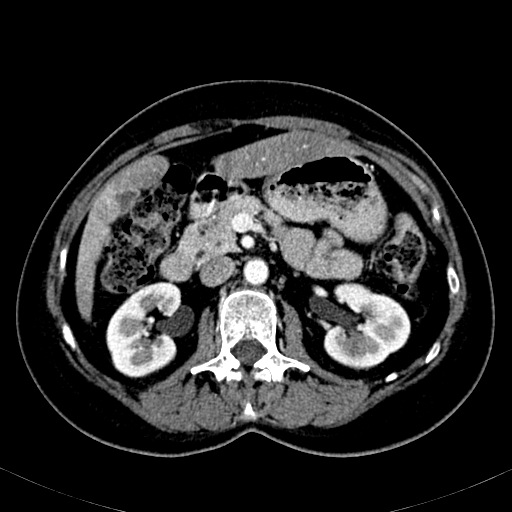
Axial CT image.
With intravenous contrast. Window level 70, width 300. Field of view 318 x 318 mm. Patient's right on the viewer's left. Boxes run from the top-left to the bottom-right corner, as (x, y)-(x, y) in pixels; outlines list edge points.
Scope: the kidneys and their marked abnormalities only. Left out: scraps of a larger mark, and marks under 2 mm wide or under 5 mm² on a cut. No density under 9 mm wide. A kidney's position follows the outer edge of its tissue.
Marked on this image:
Right kidney (105, 281)-(183, 379); the slice crosses its interpolar region. Left kidney tissue: (323, 282)-(412, 369), at the level of its interpolar region.
No focal abnormality is marked in the right kidney on this image.